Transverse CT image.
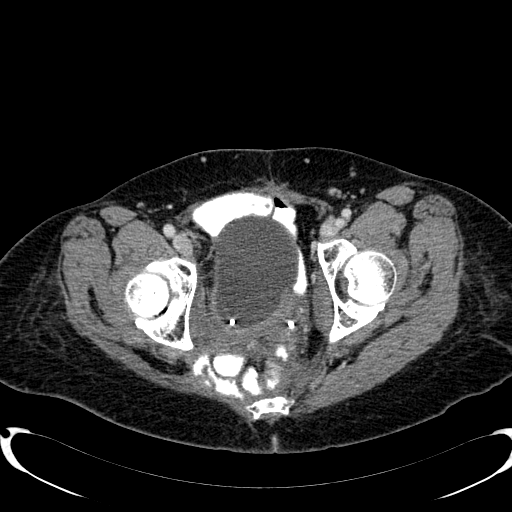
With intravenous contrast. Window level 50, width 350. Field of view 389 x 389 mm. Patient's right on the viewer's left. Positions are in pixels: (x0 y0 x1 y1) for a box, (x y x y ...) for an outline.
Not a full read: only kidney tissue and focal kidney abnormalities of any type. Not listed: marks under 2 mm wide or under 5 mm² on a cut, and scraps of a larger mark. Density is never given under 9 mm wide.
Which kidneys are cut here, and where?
No kidney is on this slice, which lies about 17 cm below the level of the kidneys.
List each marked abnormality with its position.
None.